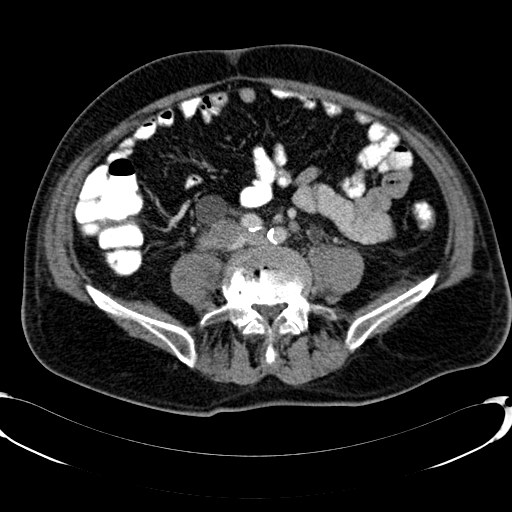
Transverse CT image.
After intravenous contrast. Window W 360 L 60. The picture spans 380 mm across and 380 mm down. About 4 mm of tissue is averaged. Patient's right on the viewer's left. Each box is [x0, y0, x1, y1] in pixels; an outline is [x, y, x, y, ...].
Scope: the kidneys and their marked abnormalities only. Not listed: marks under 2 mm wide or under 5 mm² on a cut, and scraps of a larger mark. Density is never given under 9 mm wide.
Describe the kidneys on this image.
This slice is roughly 3 cm below the level of the kidneys and shows no kidney.